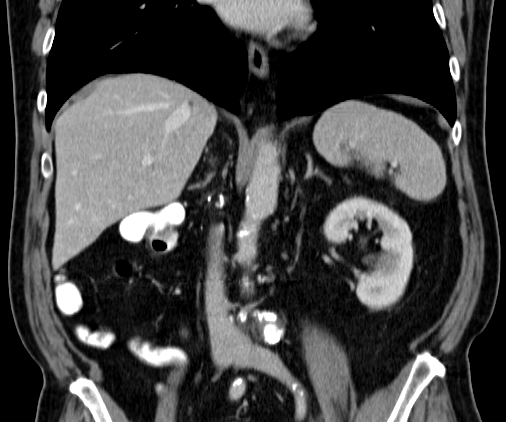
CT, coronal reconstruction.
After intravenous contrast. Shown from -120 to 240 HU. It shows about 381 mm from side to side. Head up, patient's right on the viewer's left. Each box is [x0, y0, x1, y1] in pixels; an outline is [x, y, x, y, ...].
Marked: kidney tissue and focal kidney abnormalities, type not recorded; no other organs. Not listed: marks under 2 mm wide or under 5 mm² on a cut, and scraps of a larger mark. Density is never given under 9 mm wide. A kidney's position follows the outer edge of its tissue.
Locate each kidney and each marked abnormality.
The right renal fossa holds no kidney. Left kidney tissue: outline [352, 197, 366, 197, 386, 205, 407, 222, 412, 234, 412, 270, 404, 293, 394, 304, 388, 307, 381, 309, 370, 308, 359, 299, 356, 293, 356, 284, 359, 275, 361, 273, 370, 271, 381, 255, 381, 239, 383, 237, 383, 232, 379, 224, 375, 220, 364, 220, 355, 222, 349, 230, 348, 239, 342, 244, 332, 244, 327, 240, 323, 232, 324, 224, 329, 213, 337, 205].
No focal lesion is recorded in the left kidney on this cut.